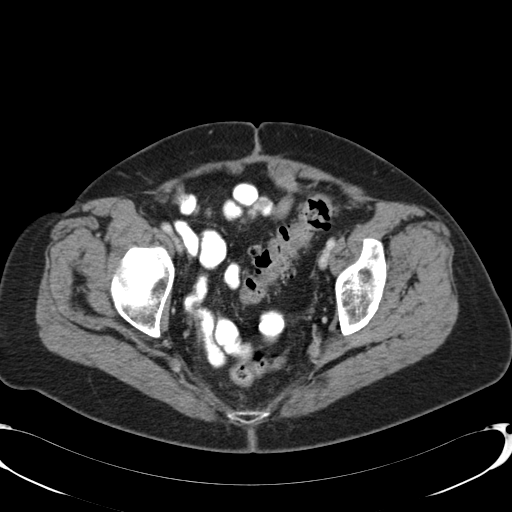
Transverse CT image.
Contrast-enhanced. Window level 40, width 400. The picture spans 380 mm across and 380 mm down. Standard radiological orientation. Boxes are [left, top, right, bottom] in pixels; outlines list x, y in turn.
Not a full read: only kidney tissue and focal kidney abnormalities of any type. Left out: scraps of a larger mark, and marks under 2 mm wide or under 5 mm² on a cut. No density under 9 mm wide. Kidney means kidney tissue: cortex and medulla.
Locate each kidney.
The slice lies below the level of the kidneys, by roughly 13 cm; no kidney tissue is cut.
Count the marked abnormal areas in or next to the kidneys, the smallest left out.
None.